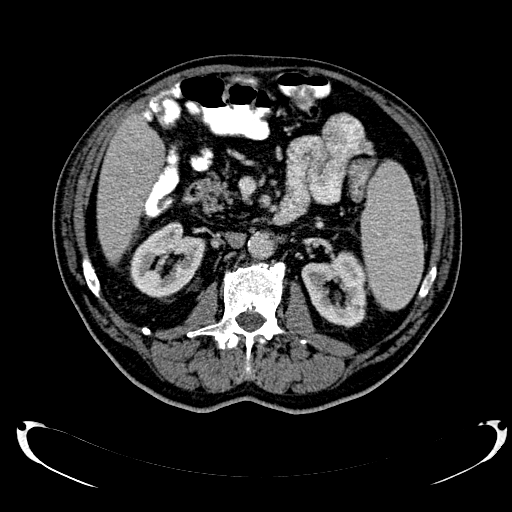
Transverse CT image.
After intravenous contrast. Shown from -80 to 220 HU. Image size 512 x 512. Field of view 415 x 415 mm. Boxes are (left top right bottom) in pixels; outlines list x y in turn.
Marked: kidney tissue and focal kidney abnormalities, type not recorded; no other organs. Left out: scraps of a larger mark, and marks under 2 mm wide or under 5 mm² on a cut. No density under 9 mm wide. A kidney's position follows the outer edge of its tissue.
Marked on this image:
Right kidney tissue: outline (172 223 180 224 182 228 183 237 190 240 192 238 200 238 203 240 205 245 203 251 203 259 195 274 174 293 163 296 156 296 145 293 138 289 134 282 132 276 133 258 138 249 147 238); the slice crosses its interpolar region. The left renal parenchyma is at (299 250 367 330).
[{"finding": "focal lesion", "kidney": "right", "site": "posteromedial part", "size": "13 x 9 mm", "location": "(189 276 204 293)"}]
No focal abnormality is marked in the left kidney on this image.